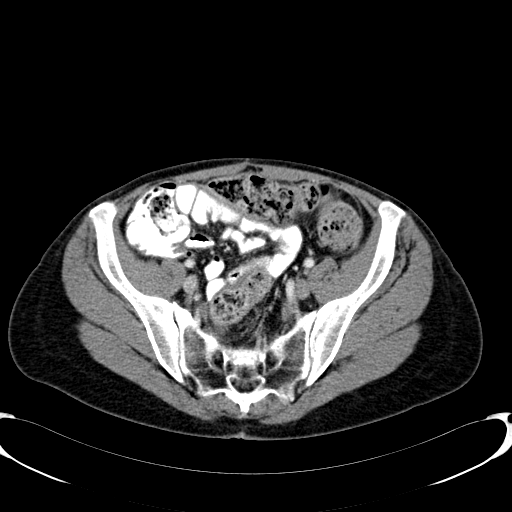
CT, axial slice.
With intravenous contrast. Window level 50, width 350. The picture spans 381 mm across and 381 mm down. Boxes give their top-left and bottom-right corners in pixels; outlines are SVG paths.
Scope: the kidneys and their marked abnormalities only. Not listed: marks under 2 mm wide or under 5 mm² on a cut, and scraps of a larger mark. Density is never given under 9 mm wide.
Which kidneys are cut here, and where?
The slice lies below the level of the kidneys, by roughly 10 cm; no kidney tissue is cut.
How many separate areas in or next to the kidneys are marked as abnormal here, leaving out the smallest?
None.